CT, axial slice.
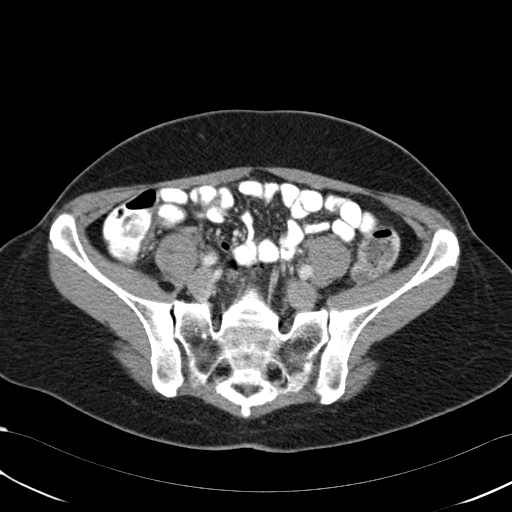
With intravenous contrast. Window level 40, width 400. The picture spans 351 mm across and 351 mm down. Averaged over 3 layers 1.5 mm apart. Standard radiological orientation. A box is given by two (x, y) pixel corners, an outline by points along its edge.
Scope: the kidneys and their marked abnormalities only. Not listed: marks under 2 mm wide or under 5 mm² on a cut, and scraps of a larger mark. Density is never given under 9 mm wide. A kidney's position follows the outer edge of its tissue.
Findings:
No kidney is on this slice, which lies roughly 7 cm below the level of the kidneys.